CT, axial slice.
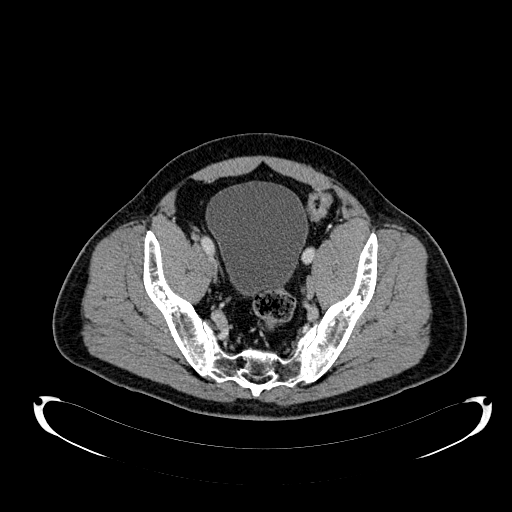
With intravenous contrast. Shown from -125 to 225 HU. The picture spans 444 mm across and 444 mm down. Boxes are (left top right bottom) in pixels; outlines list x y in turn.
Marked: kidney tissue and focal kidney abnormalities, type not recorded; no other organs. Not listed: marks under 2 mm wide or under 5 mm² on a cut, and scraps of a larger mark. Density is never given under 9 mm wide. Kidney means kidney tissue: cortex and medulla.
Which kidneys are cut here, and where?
The slice lies below the level of the kidneys, by roughly 11 cm; no kidney tissue is cut.
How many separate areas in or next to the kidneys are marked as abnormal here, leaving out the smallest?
None.